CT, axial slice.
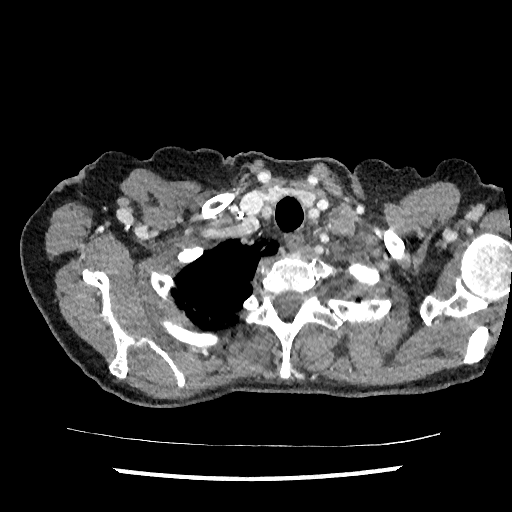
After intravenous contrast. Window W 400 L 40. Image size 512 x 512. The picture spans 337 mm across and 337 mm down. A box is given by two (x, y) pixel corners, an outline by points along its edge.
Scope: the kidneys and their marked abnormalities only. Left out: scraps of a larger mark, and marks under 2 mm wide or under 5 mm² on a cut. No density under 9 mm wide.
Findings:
The slice lies above the level of the kidneys, by roughly 26 cm; no kidney tissue is cut.